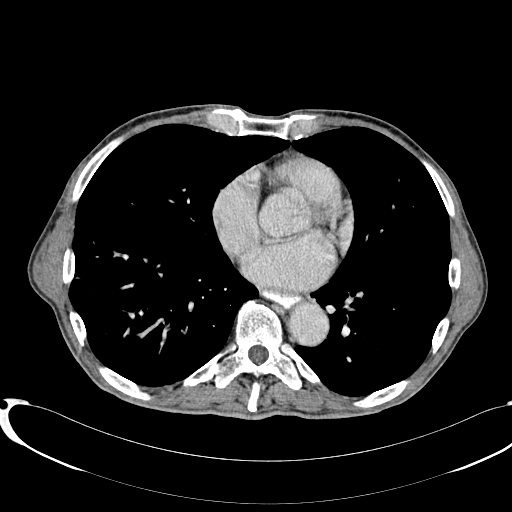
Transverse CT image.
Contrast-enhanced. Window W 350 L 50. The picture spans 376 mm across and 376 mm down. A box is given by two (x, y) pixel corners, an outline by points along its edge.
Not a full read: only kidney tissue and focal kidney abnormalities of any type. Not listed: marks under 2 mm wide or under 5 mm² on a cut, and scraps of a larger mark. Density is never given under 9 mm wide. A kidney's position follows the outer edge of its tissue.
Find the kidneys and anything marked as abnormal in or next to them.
This slice is about 8 cm above the level of the kidneys and shows no kidney.